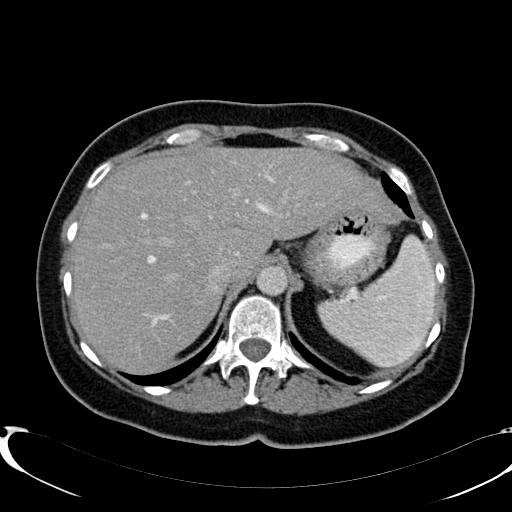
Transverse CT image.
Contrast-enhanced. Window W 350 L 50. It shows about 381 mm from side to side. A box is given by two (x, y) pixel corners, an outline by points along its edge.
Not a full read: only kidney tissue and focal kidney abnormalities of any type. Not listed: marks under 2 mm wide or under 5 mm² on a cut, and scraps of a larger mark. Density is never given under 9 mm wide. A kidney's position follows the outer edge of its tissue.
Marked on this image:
This slice is less than 3 cm above the level of the kidneys and shows no kidney.